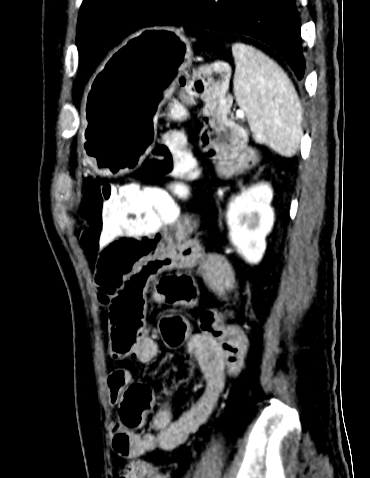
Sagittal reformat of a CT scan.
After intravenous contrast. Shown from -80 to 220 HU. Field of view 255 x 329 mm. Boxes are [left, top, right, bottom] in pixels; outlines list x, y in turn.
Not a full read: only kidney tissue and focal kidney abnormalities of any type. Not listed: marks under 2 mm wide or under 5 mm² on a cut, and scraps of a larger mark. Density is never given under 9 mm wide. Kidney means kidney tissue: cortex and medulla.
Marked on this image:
Left kidney tissue: [224, 182, 276, 265].